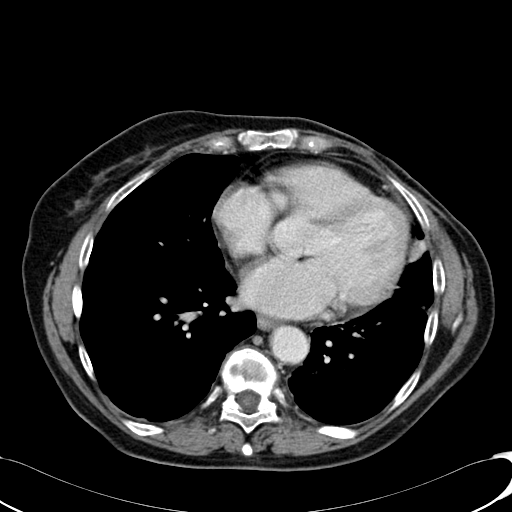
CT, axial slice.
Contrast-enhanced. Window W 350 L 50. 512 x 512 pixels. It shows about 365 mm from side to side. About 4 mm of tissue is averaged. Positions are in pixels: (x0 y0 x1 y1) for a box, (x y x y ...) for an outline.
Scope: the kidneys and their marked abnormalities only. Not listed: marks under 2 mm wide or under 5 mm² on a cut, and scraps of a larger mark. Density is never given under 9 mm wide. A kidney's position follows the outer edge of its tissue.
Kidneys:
The slice lies above the level of the kidneys, by roughly 7 cm; no kidney tissue is cut.